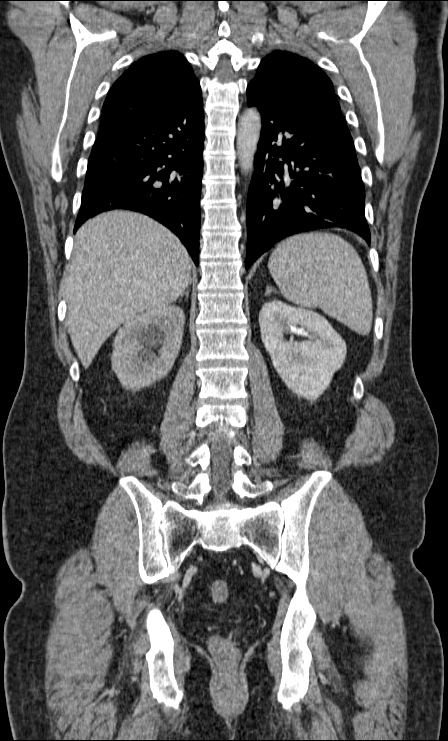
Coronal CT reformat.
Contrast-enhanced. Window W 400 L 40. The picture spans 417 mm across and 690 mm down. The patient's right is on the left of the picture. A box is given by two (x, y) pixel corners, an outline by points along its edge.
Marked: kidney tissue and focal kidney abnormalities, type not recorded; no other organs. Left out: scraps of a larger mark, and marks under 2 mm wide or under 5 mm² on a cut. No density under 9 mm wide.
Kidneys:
The right renal parenchyma is at (110, 304)-(186, 390). Left kidney tissue: (258, 298)-(349, 401).
No focal abnormality is marked in either kidney on this image.